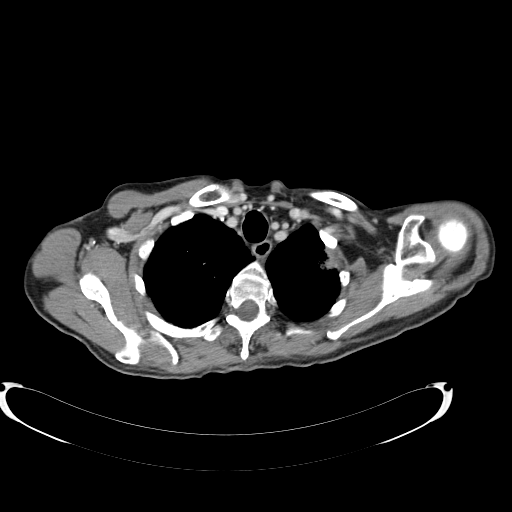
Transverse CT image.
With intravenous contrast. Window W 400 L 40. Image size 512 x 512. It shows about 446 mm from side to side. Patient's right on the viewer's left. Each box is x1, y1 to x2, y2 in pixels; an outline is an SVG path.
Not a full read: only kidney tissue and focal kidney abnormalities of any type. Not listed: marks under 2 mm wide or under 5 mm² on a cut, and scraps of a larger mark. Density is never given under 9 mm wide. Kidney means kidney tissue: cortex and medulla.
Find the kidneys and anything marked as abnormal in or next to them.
This slice is about 26 cm above the level of the kidneys and shows no kidney.